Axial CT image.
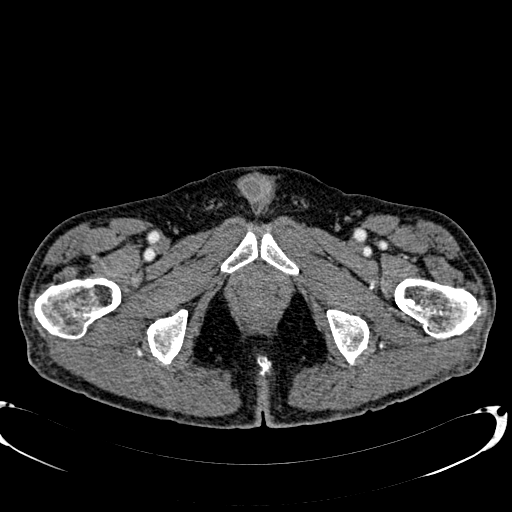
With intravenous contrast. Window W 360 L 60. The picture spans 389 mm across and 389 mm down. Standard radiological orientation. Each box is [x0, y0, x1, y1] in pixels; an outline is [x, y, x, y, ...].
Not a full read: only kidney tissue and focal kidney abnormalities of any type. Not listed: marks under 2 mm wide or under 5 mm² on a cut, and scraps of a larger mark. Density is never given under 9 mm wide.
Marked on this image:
No kidney is on this slice, which lies roughly 21 cm below the level of the kidney.